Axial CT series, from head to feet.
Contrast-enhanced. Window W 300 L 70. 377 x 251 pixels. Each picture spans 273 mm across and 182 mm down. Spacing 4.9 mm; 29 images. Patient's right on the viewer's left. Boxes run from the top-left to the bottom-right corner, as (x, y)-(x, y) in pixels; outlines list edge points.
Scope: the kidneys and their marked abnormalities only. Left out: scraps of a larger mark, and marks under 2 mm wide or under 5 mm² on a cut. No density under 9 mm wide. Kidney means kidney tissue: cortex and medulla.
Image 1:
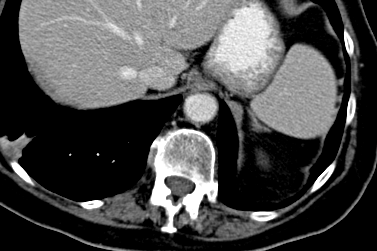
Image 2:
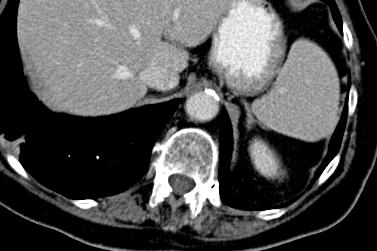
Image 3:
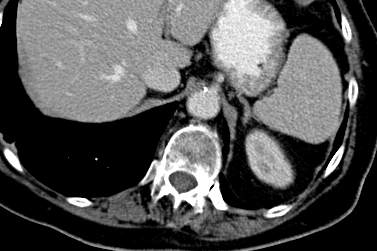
The left kidney comes into view on image 2. On image 3, left kidney (244, 128)-(296, 190). No lesion is marked on images 1 to 3.
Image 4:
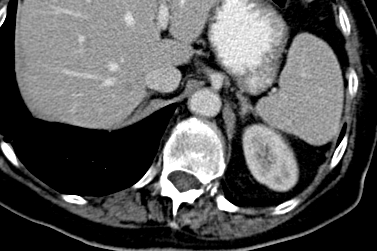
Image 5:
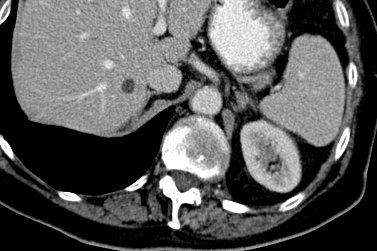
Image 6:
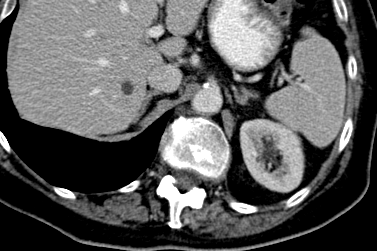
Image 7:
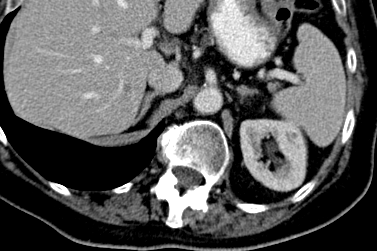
On image 4, left kidney (240, 122)-(300, 193). Lesion of the left kidney, anterolateral part, at the junction of the mid portion and upper pole, 5 mm, seen on image 7, (292, 132)-(298, 138).
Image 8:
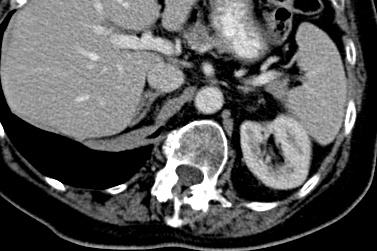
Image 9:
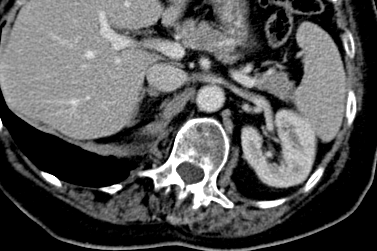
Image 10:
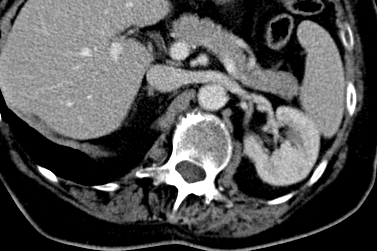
Image 10: left kidney (242, 104)-(322, 187).
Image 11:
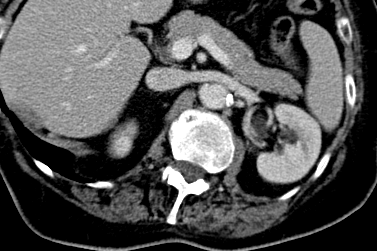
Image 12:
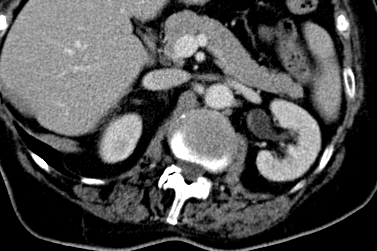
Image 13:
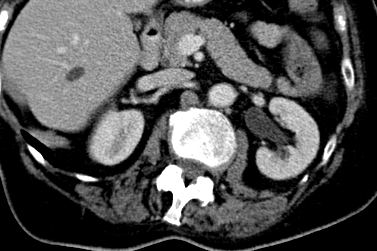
The right kidney comes into view on image 11. Image 13: right kidney (87, 106)-(146, 167) and left kidney (253, 95)-(322, 182). No lesion is marked on images 11 to 13.
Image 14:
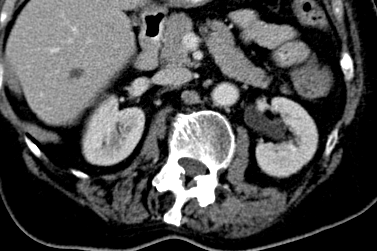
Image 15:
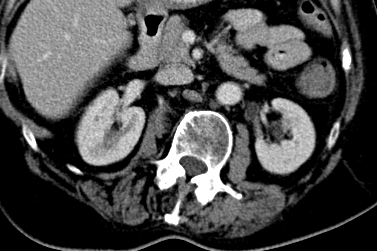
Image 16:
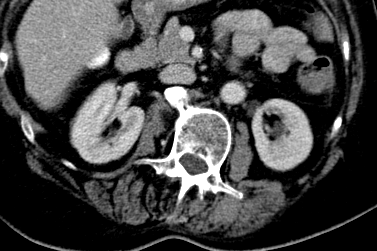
On image 14, right kidney (80, 93)-(147, 168) and left kidney (253, 95)-(321, 179). Lesion of the right kidney, on image 15 at (94, 116)-(100, 122); under 5 mm on this cut.
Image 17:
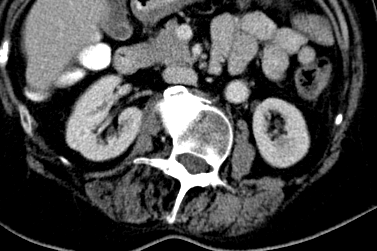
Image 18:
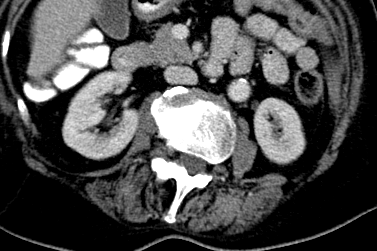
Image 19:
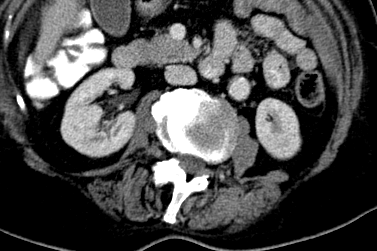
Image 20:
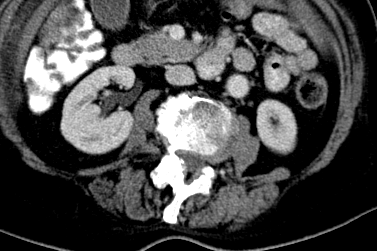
On image 19, right kidney (58, 66)-(137, 159) and left kidney (254, 97)-(303, 161). No lesion is marked on images 17 to 20.
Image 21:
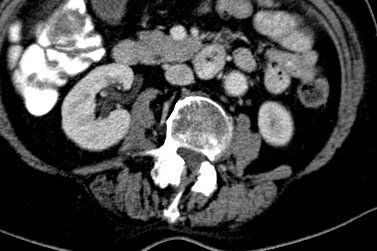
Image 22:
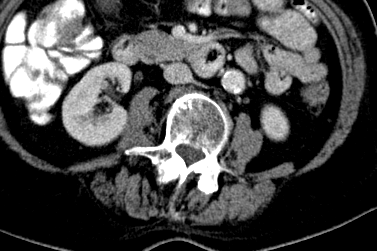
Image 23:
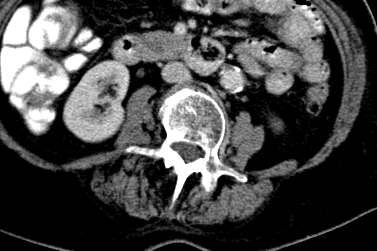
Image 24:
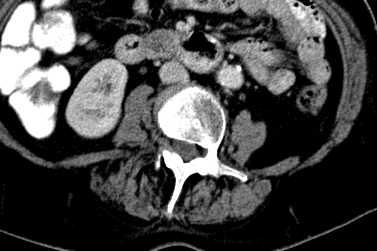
On image 21, right kidney (59, 61)-(136, 153) and left kidney (256, 100)-(296, 149). Images 21 to 24: no lesion recorded. Left kidney: last seen on image 22.
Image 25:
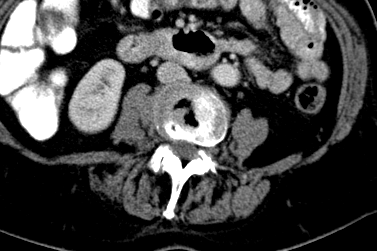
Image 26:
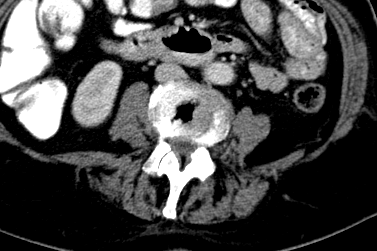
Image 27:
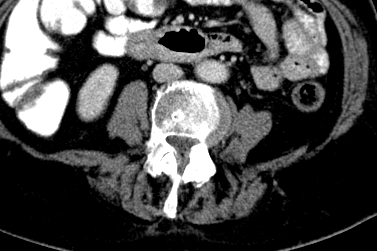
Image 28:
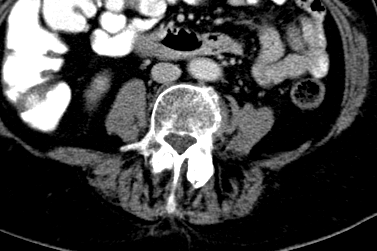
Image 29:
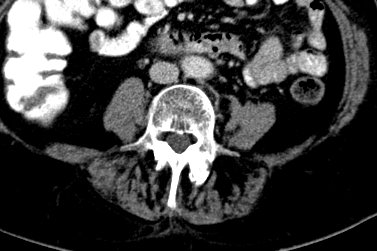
On image 27, right kidney (75, 63)-(120, 123). No lesion is marked on images 25 to 29. Right kidney: last seen on image 28.
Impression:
Right kidney: about 10.5 cm long, about 130 mL of kidney tissue, one marked lesion.
Left kidney: about 11.5 cm long, about 140 mL of kidney tissue, one marked lesion.